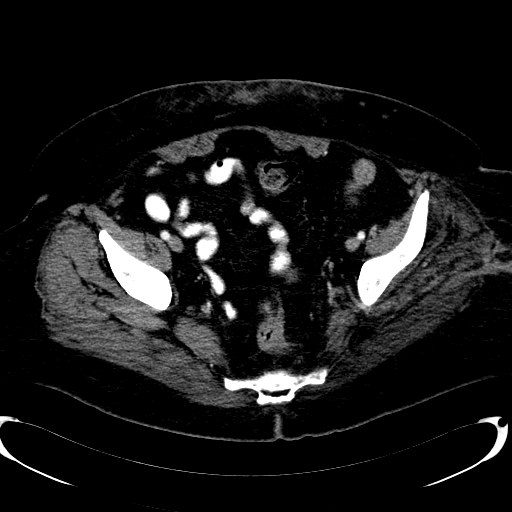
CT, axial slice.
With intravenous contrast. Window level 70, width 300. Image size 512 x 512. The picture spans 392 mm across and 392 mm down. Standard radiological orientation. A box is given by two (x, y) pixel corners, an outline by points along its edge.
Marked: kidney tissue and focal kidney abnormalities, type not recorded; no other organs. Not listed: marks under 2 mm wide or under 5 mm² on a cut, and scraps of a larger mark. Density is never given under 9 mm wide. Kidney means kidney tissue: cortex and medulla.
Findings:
This slice is about 14 cm below the level of the kidneys and shows no kidney.